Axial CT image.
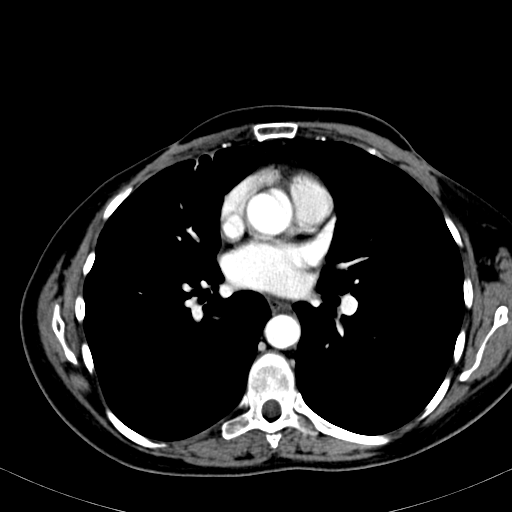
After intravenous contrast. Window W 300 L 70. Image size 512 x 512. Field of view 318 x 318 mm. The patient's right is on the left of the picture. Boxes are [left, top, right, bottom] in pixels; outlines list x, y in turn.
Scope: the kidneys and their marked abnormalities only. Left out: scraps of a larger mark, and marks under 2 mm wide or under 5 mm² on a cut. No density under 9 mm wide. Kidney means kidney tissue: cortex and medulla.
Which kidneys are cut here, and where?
The slice lies above the level of the kidneys, by about 12 cm; no kidney tissue is cut.
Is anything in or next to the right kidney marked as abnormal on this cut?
No.
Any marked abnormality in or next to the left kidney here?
No.